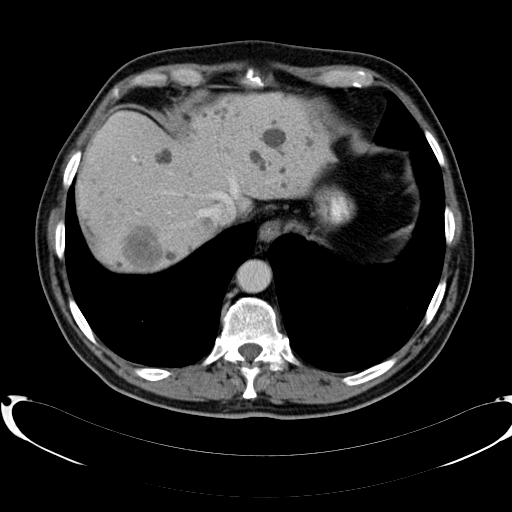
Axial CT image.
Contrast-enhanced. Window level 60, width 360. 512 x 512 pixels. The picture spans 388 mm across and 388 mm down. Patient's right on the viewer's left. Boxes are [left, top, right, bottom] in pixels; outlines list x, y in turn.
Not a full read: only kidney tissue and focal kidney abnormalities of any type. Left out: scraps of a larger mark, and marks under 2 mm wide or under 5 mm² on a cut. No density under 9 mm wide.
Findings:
This slice is roughly 6 cm above the level of the kidneys and shows no kidney.